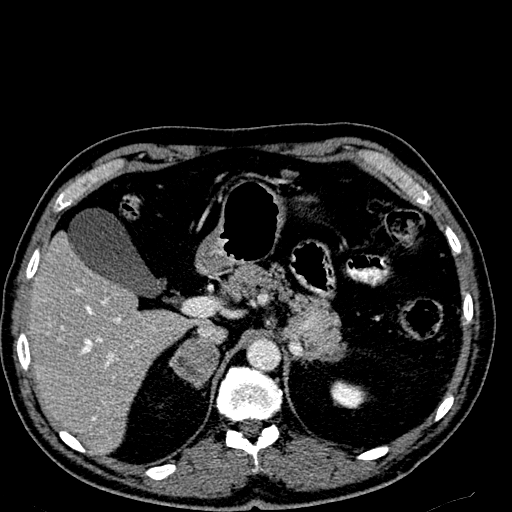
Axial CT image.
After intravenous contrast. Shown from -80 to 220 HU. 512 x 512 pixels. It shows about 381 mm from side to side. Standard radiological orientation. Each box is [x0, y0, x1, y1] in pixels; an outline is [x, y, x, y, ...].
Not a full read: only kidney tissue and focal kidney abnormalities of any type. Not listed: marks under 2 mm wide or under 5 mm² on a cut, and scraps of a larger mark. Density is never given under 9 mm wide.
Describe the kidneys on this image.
The right kidney ends at about this level. Left kidney tissue: outline [336, 382, 343, 382, 346, 384, 351, 384, 352, 386, 359, 387, 364, 392, 364, 399, 361, 401, 359, 406, 354, 407, 353, 409, 351, 407, 343, 406, 342, 404, 336, 402, 333, 399, 331, 394, 331, 388, 333, 384], at the level of its upper third.
No focal abnormality is recorded in the left kidney on this cut.